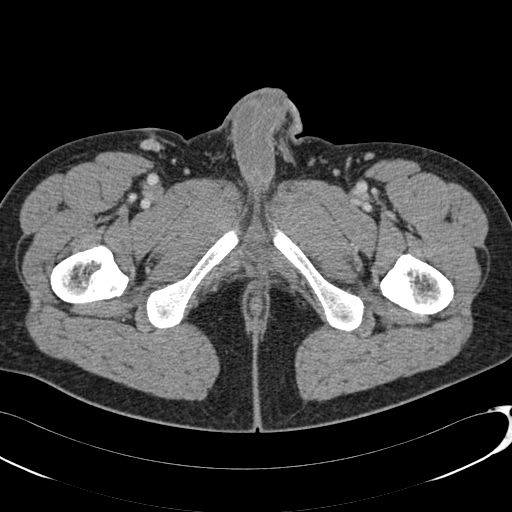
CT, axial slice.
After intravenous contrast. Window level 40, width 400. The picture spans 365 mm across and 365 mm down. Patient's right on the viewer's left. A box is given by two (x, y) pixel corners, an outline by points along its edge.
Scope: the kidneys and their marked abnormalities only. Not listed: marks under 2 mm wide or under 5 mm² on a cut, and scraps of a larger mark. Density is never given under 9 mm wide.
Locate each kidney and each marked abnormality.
The slice lies below the level of the kidneys, by roughly 25 cm; no kidney tissue is cut.